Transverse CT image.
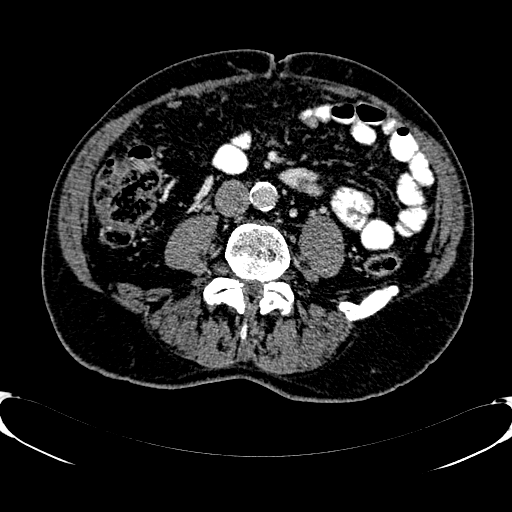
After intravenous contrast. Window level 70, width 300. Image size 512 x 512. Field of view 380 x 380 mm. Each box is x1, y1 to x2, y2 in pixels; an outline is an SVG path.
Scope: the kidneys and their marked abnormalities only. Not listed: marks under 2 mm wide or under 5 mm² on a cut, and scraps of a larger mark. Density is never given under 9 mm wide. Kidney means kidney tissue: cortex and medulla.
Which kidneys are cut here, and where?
No kidney is on this slice, which lies less than 3 cm below the level of the kidneys.
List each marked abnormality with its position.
None.